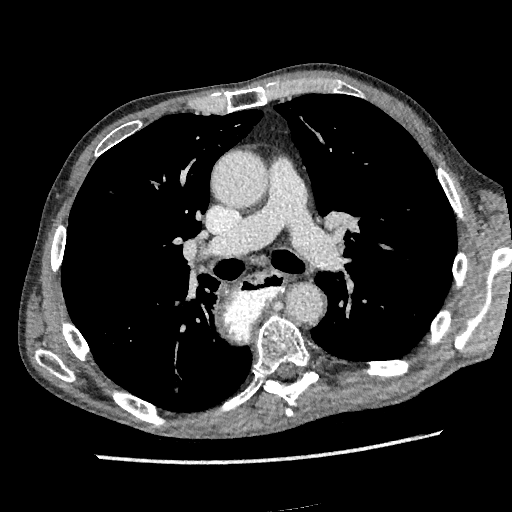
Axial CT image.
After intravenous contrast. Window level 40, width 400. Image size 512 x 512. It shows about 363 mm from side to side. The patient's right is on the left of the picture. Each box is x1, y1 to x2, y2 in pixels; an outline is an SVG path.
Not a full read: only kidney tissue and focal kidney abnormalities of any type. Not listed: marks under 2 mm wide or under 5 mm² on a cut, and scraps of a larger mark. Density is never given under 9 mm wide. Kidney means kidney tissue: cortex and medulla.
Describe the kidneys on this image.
No kidney is on this slice, which lies about 11 cm above the level of the kidneys.